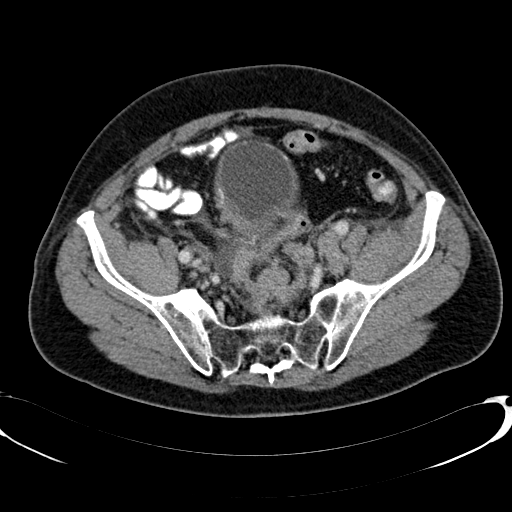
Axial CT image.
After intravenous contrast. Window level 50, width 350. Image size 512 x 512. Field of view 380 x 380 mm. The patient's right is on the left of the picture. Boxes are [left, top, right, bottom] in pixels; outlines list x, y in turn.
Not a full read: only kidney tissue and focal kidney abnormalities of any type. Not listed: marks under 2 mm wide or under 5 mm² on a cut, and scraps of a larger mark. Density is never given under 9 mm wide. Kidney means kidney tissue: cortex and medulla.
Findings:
No kidney is on this slice, which lies roughly 9 cm below the level of the kidneys.